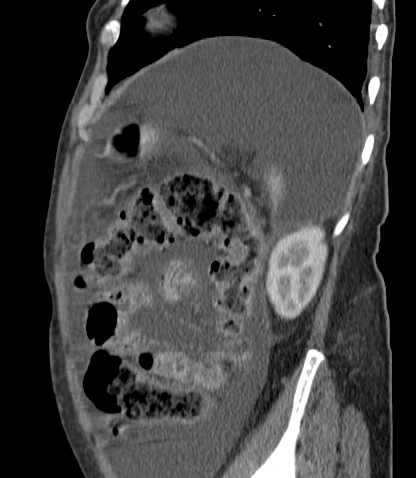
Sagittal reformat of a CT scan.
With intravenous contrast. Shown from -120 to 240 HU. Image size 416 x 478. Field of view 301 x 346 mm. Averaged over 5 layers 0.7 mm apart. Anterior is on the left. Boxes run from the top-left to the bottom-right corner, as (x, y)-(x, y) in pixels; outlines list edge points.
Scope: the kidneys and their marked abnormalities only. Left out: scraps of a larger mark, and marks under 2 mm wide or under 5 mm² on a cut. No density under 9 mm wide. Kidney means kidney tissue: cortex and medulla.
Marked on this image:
Left kidney tissue: outline (301, 230) (317, 230) (321, 233) (324, 238) (325, 253) (323, 276) (312, 299) (304, 310) (296, 317) (286, 319) (280, 315) (270, 303) (266, 275) (278, 240) (288, 233) (297, 232).
The left kidney shows no marked focal lesion here.